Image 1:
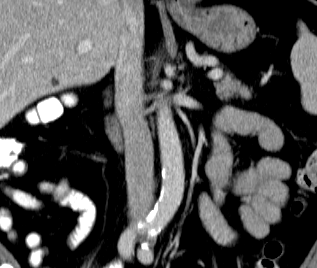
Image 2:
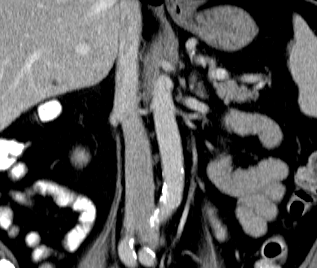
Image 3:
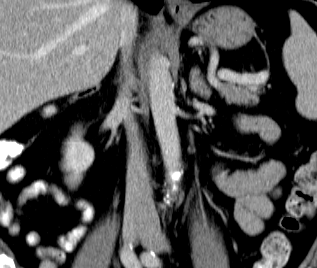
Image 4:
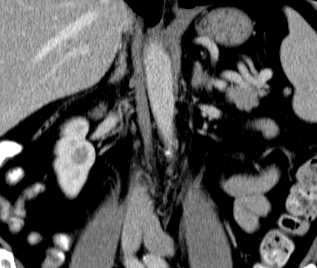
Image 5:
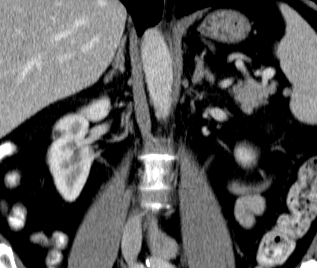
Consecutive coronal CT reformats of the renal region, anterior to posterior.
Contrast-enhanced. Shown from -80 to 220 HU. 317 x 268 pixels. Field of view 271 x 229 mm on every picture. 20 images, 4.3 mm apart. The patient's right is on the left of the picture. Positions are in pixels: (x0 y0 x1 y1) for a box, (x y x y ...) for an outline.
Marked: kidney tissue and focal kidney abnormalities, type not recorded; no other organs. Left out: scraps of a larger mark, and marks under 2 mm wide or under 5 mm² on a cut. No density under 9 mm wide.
The right kidney comes into view on image 2. The left kidney comes into view on image 5. The right kidney shows a lesion that goes on past image 5.
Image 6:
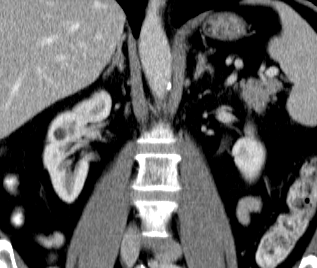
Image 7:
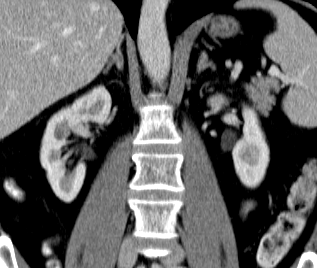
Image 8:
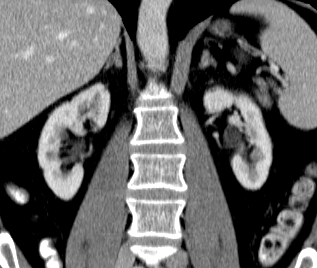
On image 7, right kidney (39 85 114 205). 12 x 11 mm lesion of the right kidney, anterior mid portion, on images 5 to 7, widest on image 6 at (52 127 68 142); attenuation near 15 HU, darker than the nearby kidney tissue (about 130 HU).
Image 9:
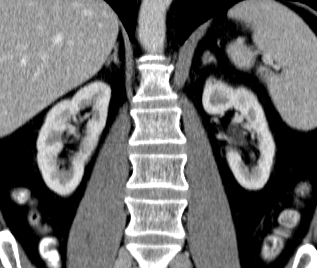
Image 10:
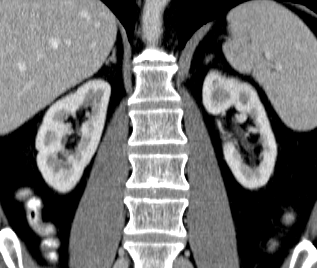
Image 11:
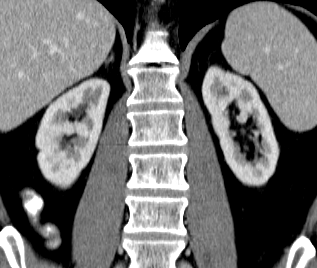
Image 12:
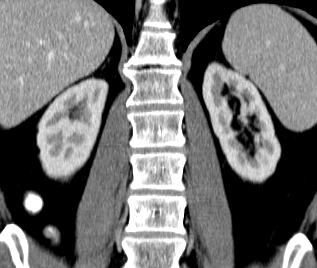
On image 9, right kidney (35 79 113 197) and left kidney (200 80 277 193).
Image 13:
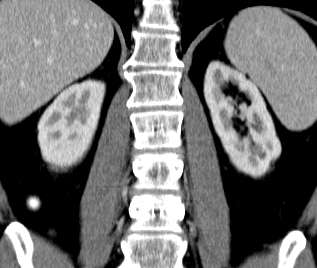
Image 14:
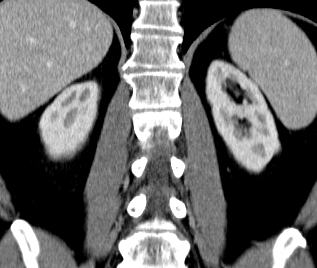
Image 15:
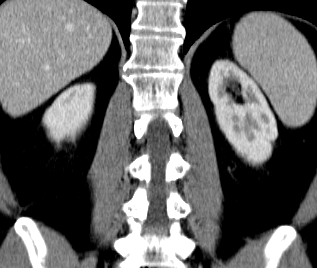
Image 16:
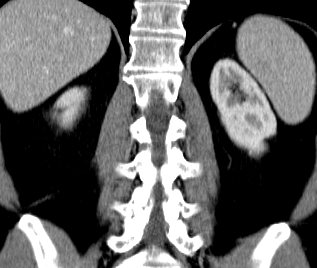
Image 14: right kidney (37 79 101 158) and left kidney (204 58 282 173). The left kidney has a lesion of 6 x 5 mm, posterolateral lower pole, on image 13 at (259 152 267 161). Right kidney: last seen on image 16.
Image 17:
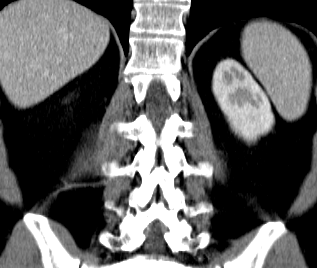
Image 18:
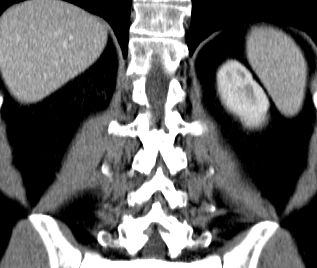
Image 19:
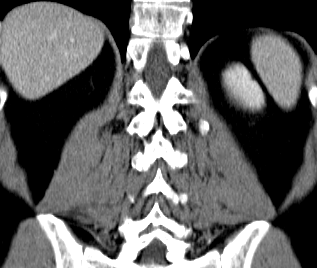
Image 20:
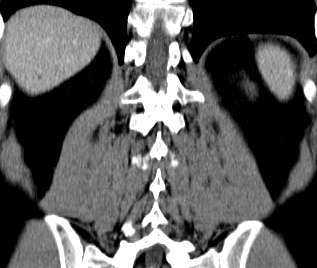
Images 17 to 20: no lesion recorded. The left kidney ends on image 19.
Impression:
Right kidney: about 11.5 cm long, about 140 mL of kidney tissue, one marked lesion.
Left kidney: about 12 cm long, about 140 mL of kidney tissue, one marked lesion.